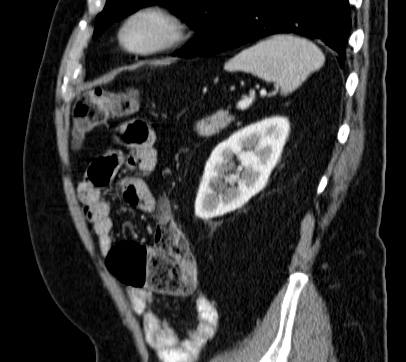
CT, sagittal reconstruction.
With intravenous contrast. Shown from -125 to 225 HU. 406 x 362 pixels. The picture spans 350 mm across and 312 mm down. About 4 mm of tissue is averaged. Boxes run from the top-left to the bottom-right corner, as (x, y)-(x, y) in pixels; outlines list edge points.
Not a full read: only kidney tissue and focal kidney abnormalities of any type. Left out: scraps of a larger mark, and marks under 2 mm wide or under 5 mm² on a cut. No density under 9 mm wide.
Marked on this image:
The left renal parenchyma is at (193, 114)-(292, 223).
[{"finding": "lesion", "kidney": "left", "notes": "seen only at its margin on this cut", "location": "(210, 180)-(223, 186)"}]